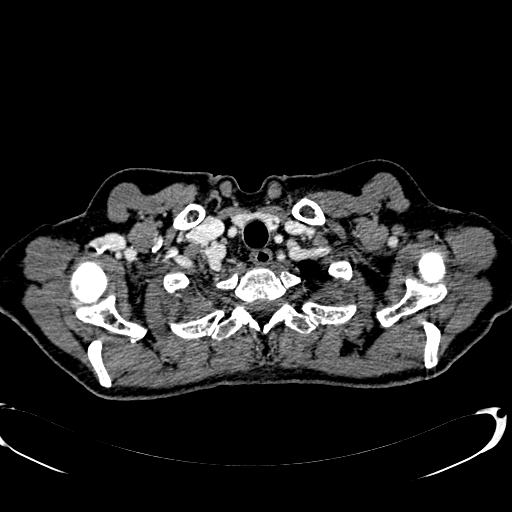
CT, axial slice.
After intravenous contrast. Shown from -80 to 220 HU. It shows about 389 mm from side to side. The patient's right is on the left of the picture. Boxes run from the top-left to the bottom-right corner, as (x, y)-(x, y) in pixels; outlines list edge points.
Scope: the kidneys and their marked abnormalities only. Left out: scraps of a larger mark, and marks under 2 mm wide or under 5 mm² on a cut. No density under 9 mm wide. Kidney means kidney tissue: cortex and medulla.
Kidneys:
This slice is roughly 27 cm above the level of the kidney and shows no kidney.